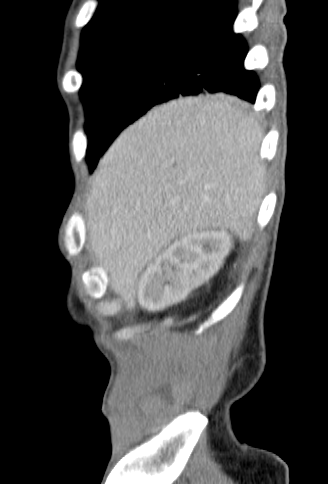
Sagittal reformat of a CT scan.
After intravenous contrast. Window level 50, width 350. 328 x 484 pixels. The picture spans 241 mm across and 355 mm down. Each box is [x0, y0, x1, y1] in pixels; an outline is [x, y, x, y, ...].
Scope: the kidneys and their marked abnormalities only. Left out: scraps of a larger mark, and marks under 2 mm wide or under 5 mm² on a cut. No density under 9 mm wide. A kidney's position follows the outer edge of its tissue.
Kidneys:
The right renal parenchyma is at [134, 229, 235, 315].
[{"finding": "focal abnormality", "kidney": "right", "notes": "under 5 mm on this cut", "location": "[203, 241, 211, 250]"}]